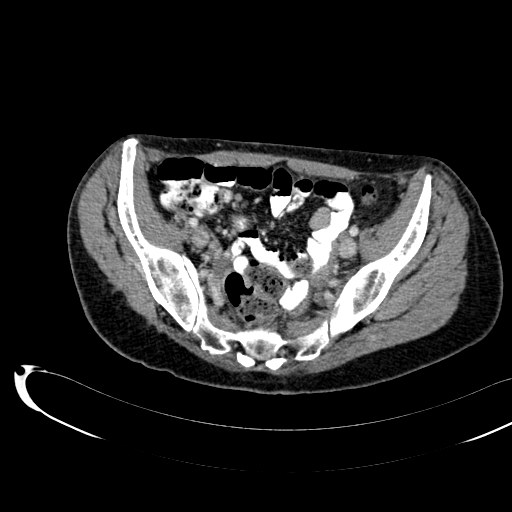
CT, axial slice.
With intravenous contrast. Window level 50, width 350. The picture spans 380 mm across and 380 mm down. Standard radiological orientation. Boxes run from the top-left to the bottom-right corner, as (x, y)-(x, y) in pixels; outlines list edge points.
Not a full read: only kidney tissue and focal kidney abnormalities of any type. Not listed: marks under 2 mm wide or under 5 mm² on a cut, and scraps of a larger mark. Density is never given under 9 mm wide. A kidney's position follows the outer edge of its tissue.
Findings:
This slice is about 13 cm below the level of the kidneys and shows no kidney.